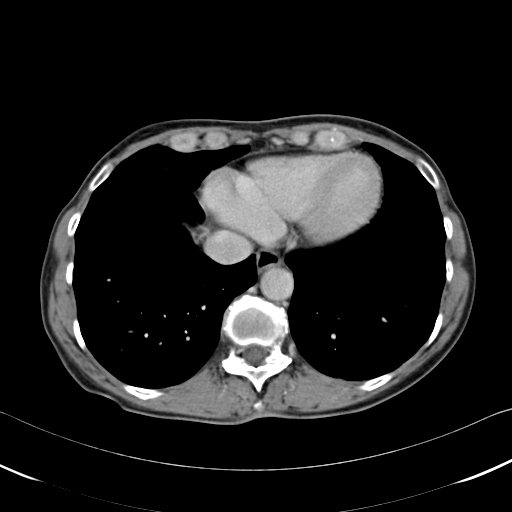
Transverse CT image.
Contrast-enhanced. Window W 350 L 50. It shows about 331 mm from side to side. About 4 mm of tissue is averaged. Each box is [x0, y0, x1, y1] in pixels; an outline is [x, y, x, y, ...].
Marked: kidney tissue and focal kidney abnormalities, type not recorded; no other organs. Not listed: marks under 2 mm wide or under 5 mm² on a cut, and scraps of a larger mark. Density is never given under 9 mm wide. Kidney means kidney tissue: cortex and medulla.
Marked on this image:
The slice lies above the level of the kidneys, by about 6 cm; no kidney tissue is cut.